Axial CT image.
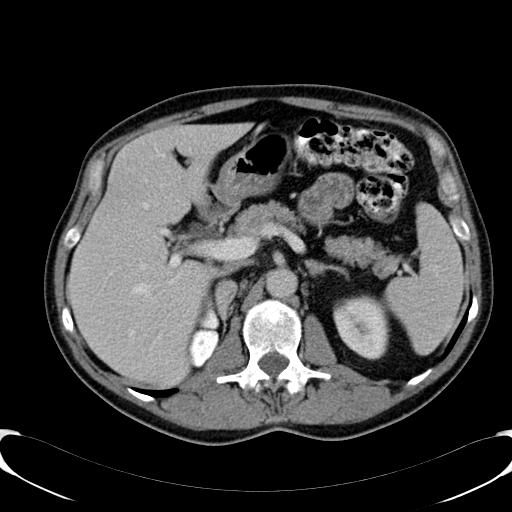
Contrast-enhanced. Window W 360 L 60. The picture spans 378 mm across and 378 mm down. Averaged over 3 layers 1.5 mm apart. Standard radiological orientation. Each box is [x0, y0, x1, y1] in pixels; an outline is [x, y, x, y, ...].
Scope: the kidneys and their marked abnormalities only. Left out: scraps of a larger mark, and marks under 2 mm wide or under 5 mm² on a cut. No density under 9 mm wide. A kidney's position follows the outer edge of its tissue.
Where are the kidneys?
No right kidney on this image. Left kidney tissue: outline [356, 300, 367, 300, 375, 302, 382, 309, 385, 321, 386, 340, 382, 352, 377, 356, 380, 358, 367, 358, 366, 356, 353, 350, 347, 345, 344, 338, 344, 337, 342, 339, 342, 337, 339, 334, 338, 324, 336, 321, 336, 312, 338, 307, 344, 302, 352, 302], cut through its upper pole.
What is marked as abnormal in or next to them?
The left kidney shows no marked focal abnormality here.